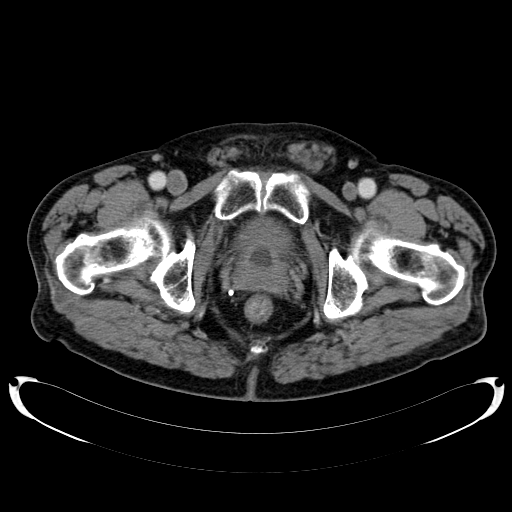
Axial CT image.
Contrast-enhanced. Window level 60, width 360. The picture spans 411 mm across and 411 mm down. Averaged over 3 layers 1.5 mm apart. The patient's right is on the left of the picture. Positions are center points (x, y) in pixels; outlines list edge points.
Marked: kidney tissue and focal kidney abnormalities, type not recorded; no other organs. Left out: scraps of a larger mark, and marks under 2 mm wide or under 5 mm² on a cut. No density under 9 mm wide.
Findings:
No kidney is on this slice, which lies roughly 17 cm below the level of the kidneys.